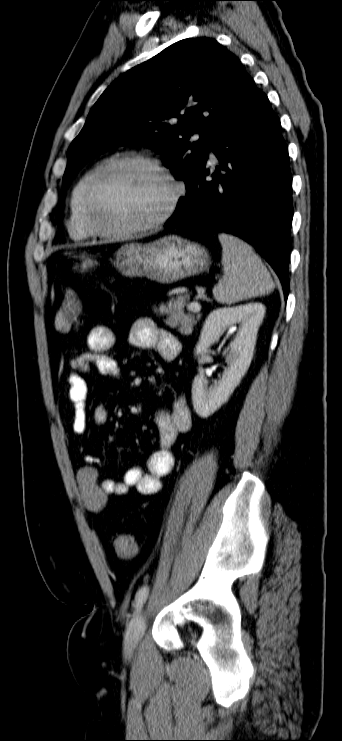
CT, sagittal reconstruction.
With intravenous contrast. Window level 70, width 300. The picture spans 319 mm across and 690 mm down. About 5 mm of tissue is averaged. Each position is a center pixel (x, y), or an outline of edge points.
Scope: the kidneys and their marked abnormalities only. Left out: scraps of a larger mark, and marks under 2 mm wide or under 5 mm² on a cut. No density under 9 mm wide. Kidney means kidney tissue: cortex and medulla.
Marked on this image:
Left kidney tissue: outline (252, 302) (263, 304) (265, 306) (265, 314) (257, 333) (254, 350) (249, 366) (230, 397) (210, 417) (202, 418) (196, 411) (192, 399) (194, 380) (197, 374) (202, 374) (211, 381) (213, 381) (223, 373) (223, 370) (226, 367) (226, 359) (223, 355) (223, 350) (233, 340) (238, 333) (224, 332) (217, 343) (214, 346) (206, 349) (196, 359) (195, 348) (206, 319) (215, 309) (222, 309) (225, 307) (238, 307) (240, 305).
No focal abnormality is marked in the left kidney on this image.